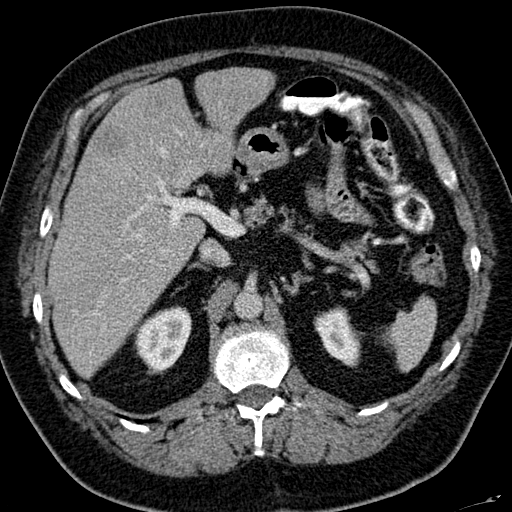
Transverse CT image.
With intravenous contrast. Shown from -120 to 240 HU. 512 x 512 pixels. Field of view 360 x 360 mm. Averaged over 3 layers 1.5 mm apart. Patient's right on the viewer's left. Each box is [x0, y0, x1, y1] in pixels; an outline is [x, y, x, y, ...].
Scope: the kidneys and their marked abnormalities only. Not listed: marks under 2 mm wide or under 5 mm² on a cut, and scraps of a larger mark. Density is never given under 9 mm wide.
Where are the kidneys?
The right renal parenchyma is at [133, 305, 193, 373]; the slice crosses its upper third. The left renal parenchyma is at [312, 307, 362, 368], at the level of its upper third.
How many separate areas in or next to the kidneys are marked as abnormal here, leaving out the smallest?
None.
No focal abnormality is marked in either kidney on this image.